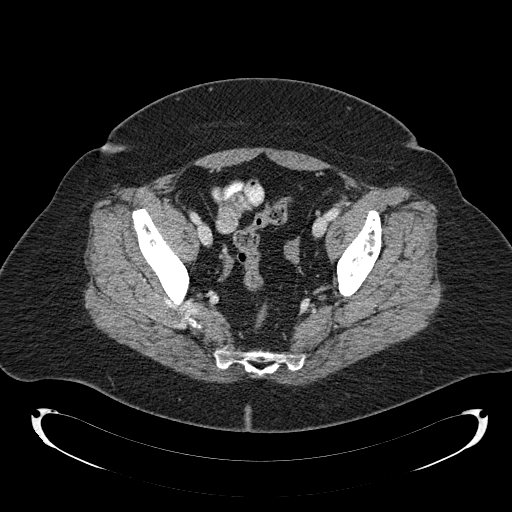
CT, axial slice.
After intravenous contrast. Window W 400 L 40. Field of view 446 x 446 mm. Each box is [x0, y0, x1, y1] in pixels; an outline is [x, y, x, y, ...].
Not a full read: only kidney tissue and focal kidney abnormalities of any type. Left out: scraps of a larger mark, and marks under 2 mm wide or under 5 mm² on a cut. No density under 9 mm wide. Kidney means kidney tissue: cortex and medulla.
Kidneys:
No kidney is on this slice, which lies roughly 11 cm below the level of the kidneys.